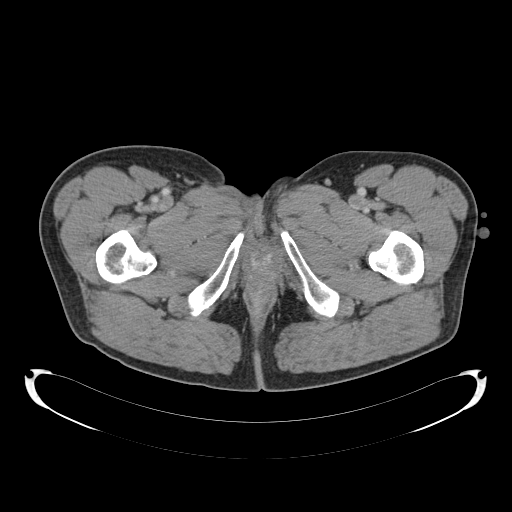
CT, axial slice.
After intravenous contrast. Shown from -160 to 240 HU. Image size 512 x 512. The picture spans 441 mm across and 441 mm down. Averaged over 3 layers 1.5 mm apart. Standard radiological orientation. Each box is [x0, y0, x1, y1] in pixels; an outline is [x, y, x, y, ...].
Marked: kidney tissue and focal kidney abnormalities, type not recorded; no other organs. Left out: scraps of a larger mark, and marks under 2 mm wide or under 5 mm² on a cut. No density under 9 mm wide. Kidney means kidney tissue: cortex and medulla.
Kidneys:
The slice lies below the level of the kidneys, by about 21 cm; no kidney tissue is cut.